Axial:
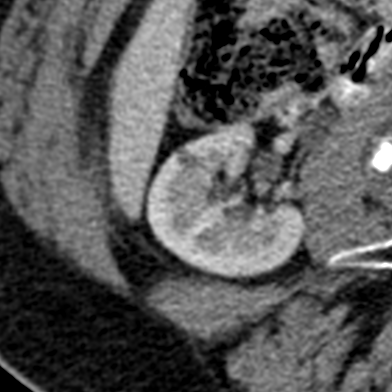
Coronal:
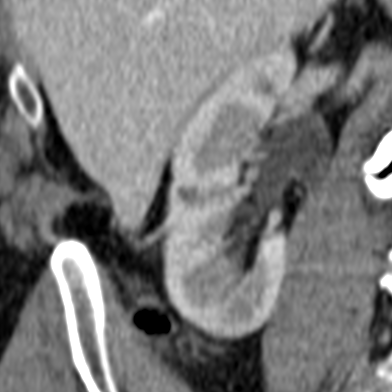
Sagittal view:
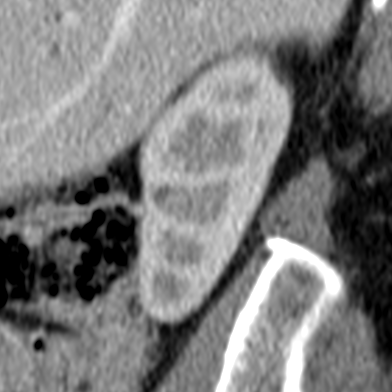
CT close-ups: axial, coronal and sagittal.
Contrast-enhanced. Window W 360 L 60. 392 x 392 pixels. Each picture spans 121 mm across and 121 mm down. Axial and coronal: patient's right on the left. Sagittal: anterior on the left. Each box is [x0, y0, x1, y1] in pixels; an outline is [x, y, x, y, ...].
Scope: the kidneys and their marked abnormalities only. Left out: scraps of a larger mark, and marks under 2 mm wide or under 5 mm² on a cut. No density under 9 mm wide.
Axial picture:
Right kidney tissue: [145, 119, 309, 284].
Focal abnormality of the right kidney, anterolateral part, 1.0 x 0.7 cm, at [172, 144, 206, 172].
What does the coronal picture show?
Right kidney [162, 42, 300, 341].
- The right kidney has a focal abnormality of 0.8 x 0.5 cm, at [174, 185, 205, 204].
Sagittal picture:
Right kidney [129, 51, 294, 326].
- 0.7 x 0.5 cm focal abnormality of the right kidney, anterior part, at [147, 184, 173, 205].
The focal abnormality at [172, 144, 206, 172] (axial), [174, 185, 205, 204] (coronal) and [147, 184, 173, 205] (sagittal) is one and the same: right kidney, anterolateral part, at the junction of the lower pole and mid portion, 9 mm wide, 7 mm deep and 5 mm tall on these cuts.